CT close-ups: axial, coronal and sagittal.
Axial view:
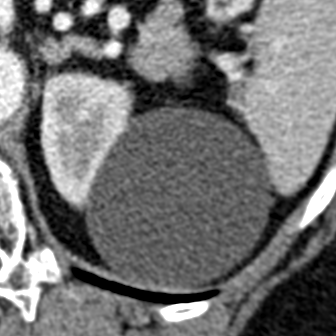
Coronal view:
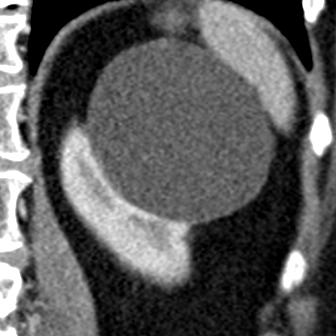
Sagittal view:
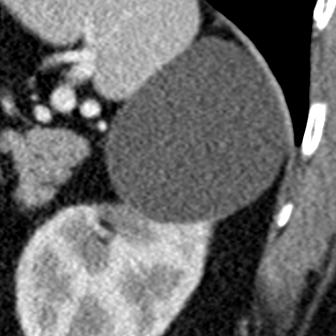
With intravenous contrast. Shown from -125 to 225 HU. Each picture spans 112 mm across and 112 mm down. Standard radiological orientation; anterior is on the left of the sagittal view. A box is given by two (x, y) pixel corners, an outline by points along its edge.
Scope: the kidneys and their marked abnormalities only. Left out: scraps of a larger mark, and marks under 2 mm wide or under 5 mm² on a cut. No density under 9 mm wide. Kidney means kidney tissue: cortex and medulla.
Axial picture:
Left kidney tissue: outline (57, 76) (87, 76) (90, 78) (97, 78) (121, 86) (127, 89) (130, 94) (130, 105) (127, 116) (133, 120) (133, 123) (116, 139) (100, 167) (94, 184) (88, 194) (87, 217) (77, 208) (72, 198) (58, 186) (45, 162) (43, 145) (40, 139) (45, 86).
- Focal abnormality of the left kidney, 63 x 58 mm, outline (175, 108) (219, 115) (242, 133) (263, 160) (267, 199) (269, 202) (269, 219) (265, 229) (238, 264) (224, 276) (211, 282) (205, 282) (195, 286) (150, 284) (131, 280) (117, 274) (105, 263) (88, 231) (87, 196) (99, 168) (116, 138) (137, 117) (157, 110); attenuation near 5 HU, close to water in density.
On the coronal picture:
Left kidney tissue: outline (84, 111) (89, 112) (86, 132) (96, 163) (123, 196) (128, 201) (147, 212) (172, 221) (189, 224) (189, 270) (181, 280) (158, 281) (127, 266) (95, 235) (75, 210) (64, 184) (61, 171) (61, 156).
Focal abnormality of the left kidney, 66 x 56 mm, outline (164, 37) (201, 45) (226, 63) (257, 96) (269, 141) (269, 166) (254, 200) (229, 213) (201, 224) (188, 224) (166, 220) (145, 212) (126, 201) (98, 169) (90, 150) (85, 130) (92, 96) (105, 67) (131, 47).
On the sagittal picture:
Left kidney tissue: outline (99, 202) (106, 204) (126, 203) (150, 221) (163, 224) (192, 224) (216, 218) (217, 222) (214, 226) (206, 261) (195, 290) (182, 309) (172, 318) (168, 328) (161, 335) (27, 335) (23, 330) (17, 308) (16, 293) (17, 270) (27, 246) (36, 232) (61, 210) (72, 204) (88, 203) (93, 206).
Focal abnormality of the left kidney, 66 x 57 mm, outline (203, 37) (216, 37) (235, 43) (243, 49) (260, 69) (278, 99) (286, 126) (284, 161) (277, 176) (259, 198) (237, 211) (194, 224) (155, 223) (134, 211) (123, 200) (107, 168) (105, 146) (113, 124) (132, 95) (176, 55).
Axial (85, 106)-(271, 288), coronal (83, 35)-(271, 226) and sagittal (103, 35)-(288, 226) show the same focal abnormality: left kidney, 61 mm wide, 60 mm deep and 62 mm tall on these cuts.